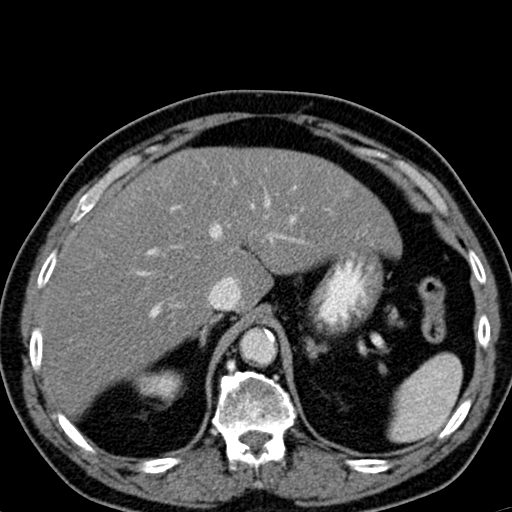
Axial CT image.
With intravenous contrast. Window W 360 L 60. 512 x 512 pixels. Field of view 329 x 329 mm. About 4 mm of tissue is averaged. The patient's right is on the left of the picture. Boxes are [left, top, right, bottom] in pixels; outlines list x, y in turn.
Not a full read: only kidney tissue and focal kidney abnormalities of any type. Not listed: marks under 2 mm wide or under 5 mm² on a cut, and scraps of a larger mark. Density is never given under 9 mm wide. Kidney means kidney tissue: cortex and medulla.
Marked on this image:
Right kidney tissue: outline [157, 373, 166, 375, 172, 375, 177, 378, 178, 388, 172, 396, 164, 398, 160, 396, 147, 395, 144, 394, 141, 391, 140, 389, 141, 381, 144, 378], at the level of its upper pole. The left kidney is not seen on this cut.
No focal abnormality is recorded in the right kidney on this cut.